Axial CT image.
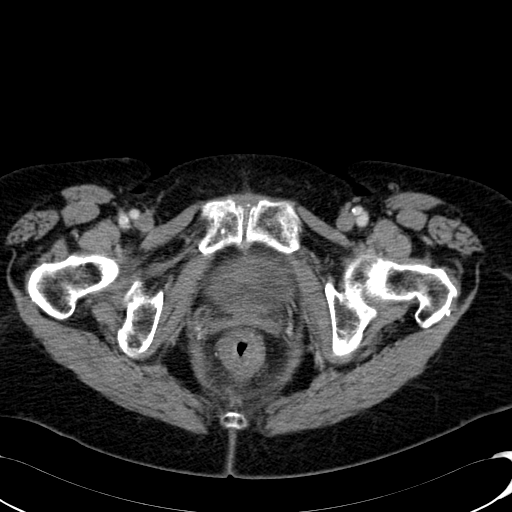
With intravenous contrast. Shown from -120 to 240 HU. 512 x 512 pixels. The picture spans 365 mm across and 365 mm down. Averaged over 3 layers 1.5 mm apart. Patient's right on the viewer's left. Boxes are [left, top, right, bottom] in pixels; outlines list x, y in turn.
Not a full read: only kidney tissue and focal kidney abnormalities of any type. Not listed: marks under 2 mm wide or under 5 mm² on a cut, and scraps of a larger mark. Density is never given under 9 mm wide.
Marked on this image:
The slice lies below the level of the kidneys, by about 16 cm; no kidney tissue is cut.